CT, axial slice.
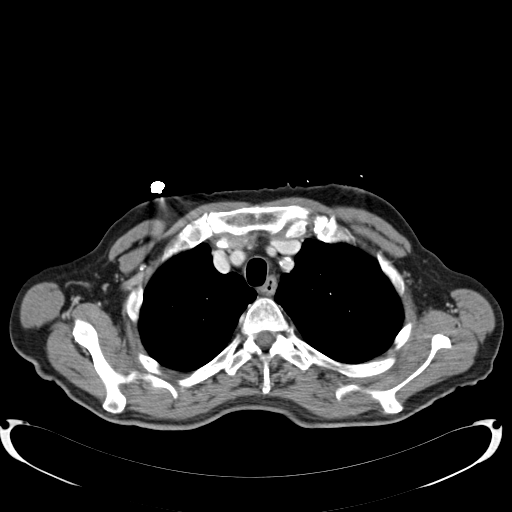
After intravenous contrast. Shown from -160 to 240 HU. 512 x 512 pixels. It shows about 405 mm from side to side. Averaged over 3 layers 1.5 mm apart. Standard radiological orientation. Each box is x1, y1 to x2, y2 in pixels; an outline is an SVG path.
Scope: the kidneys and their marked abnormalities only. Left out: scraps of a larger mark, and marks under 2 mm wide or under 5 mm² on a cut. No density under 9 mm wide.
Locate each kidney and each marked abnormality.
This slice is roughly 25 cm above the level of the kidney and shows no kidney.